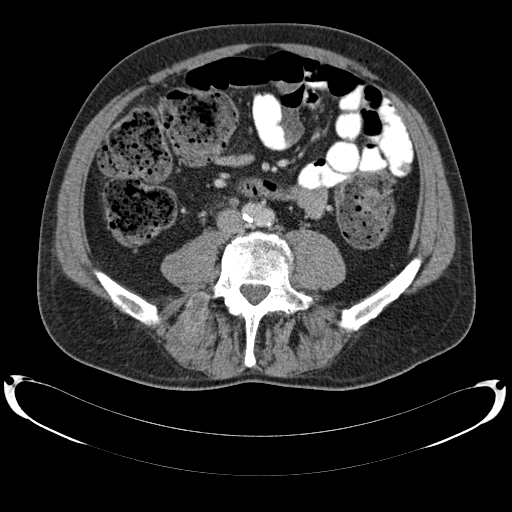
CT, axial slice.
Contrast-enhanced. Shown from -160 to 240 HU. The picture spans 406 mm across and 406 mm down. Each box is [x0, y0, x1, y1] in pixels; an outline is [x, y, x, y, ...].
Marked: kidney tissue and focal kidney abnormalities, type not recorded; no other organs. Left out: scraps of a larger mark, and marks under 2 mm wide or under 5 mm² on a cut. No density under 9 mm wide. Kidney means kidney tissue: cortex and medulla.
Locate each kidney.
No kidney is on this slice, which lies less than 3 cm below the level of the kidneys.
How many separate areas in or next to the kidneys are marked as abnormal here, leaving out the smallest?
None.